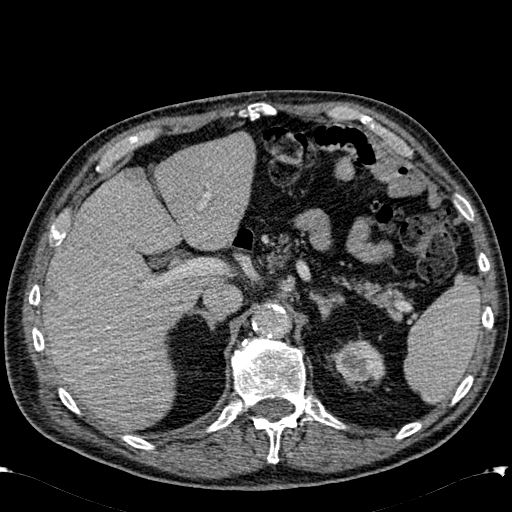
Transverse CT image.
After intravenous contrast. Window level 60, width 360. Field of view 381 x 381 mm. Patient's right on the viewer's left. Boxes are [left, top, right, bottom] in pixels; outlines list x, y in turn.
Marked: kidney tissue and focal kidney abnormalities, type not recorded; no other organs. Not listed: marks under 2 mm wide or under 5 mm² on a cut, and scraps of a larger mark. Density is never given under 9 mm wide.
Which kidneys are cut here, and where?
No right kidney on this image. Left kidney tissue: [331, 339, 388, 384], at the level of its upper pole.
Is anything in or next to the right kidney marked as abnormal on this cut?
No.
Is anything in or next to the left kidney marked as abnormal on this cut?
No. The left kidney shows no marked lesion here.